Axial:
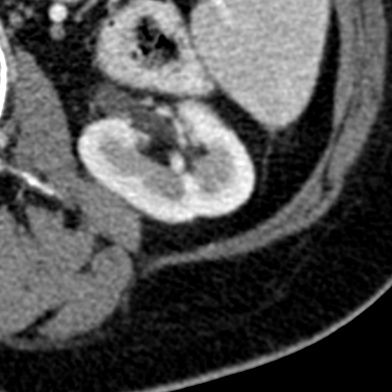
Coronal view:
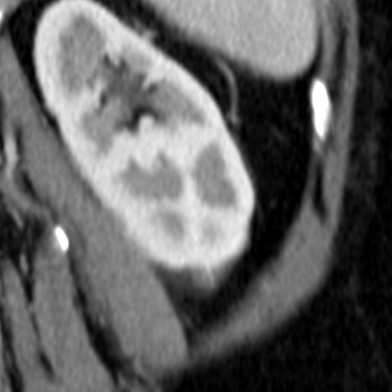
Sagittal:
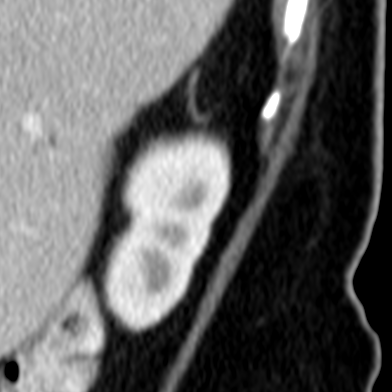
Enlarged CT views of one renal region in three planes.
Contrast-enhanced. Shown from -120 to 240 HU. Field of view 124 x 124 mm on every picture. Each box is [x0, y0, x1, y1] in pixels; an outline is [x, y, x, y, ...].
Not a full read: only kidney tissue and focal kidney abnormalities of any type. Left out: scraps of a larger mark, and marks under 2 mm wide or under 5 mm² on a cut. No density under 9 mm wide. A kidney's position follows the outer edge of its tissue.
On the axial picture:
The left renal parenchyma is at [75, 98, 258, 228].
No lesion is recorded in the left kidney on this cut.
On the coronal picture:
Left kidney [31, 0, 258, 279].
No focal abnormality is marked in the left kidney on this image.
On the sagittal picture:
Left kidney [103, 135, 233, 335].
No focal abnormality is marked in the left kidney on this image.